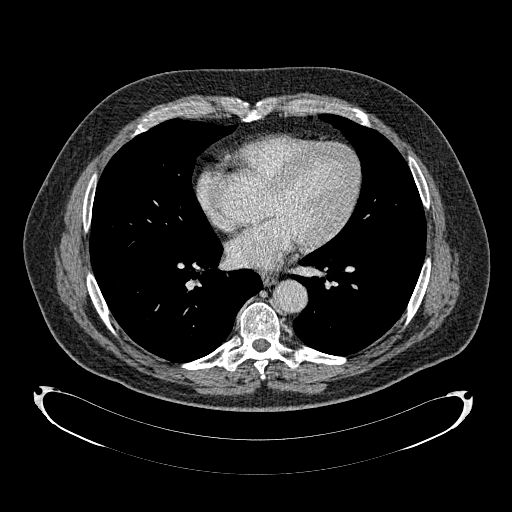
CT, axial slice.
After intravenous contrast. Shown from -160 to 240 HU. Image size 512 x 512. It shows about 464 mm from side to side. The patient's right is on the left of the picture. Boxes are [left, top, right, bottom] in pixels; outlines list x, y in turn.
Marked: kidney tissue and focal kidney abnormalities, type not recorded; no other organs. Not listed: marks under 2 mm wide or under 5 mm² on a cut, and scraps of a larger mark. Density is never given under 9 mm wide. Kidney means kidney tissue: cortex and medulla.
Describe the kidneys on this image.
The slice lies above the level of the kidneys, by about 11 cm; no kidney tissue is cut.